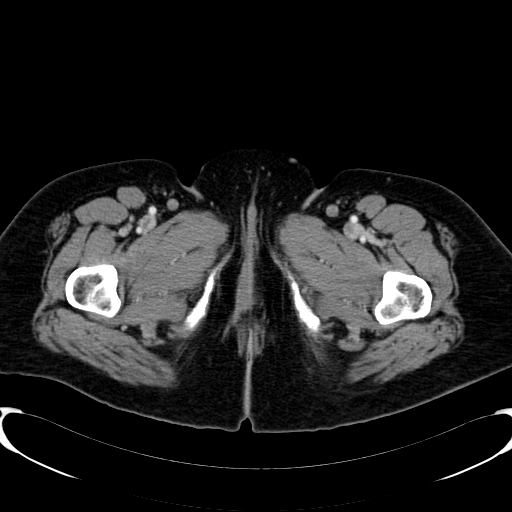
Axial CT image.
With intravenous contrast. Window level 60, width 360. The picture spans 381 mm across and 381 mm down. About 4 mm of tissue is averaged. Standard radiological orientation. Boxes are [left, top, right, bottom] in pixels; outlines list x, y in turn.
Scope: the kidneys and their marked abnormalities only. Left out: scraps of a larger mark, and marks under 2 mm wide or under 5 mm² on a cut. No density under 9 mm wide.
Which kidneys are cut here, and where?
No kidney is on this slice, which lies about 22 cm below the level of the kidneys.
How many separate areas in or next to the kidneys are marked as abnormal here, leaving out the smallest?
None.